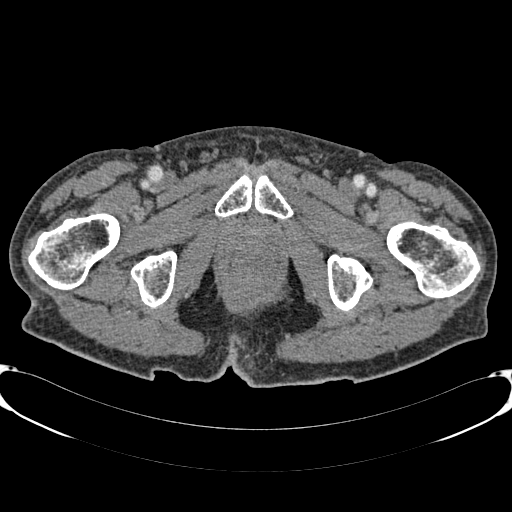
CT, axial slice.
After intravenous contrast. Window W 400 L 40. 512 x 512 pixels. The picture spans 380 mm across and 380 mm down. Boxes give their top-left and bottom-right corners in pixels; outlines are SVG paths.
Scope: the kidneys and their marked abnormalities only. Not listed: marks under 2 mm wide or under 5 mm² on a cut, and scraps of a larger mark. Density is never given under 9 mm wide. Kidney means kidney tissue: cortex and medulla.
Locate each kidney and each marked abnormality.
The slice lies below the level of the kidneys, by about 23 cm; no kidney tissue is cut.